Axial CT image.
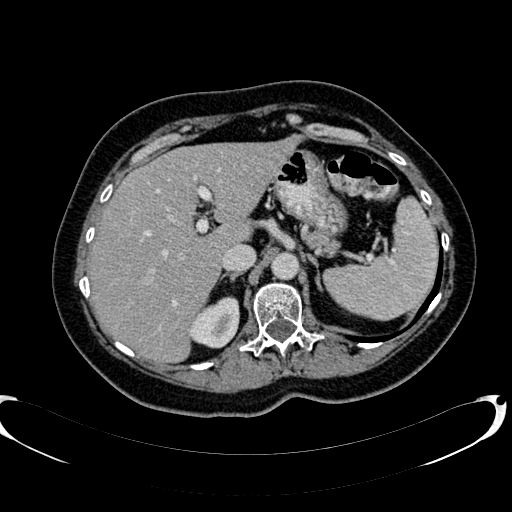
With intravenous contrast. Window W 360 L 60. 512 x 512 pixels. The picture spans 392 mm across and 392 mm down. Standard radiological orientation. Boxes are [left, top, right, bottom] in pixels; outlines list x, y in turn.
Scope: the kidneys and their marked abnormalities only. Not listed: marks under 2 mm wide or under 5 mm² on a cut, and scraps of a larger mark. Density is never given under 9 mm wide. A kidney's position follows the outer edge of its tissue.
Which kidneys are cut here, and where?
Right kidney tissue: outline [227, 298, 235, 299, 240, 308, 239, 324, 235, 336, 225, 346, 222, 346, 220, 348, 213, 348, 201, 344, 192, 336, 191, 328, 193, 323, 206, 308, 215, 306, 222, 299]; the slice crosses its upper pole. This cut lies at the very end of the left kidney.
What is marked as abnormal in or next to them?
No lesion is recorded in the right kidney on this cut.